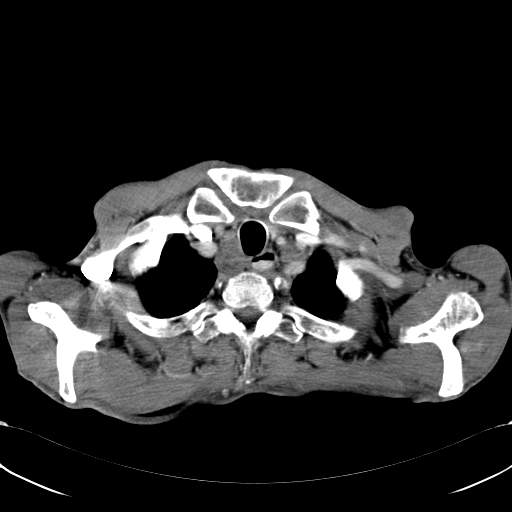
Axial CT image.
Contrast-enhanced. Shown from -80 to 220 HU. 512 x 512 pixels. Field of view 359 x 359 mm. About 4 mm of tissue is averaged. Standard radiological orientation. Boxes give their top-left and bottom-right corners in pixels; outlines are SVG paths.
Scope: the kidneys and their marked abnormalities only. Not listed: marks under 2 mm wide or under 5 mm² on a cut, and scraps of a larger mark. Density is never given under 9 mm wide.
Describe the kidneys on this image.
This slice is roughly 29 cm above the level of the kidney and shows no kidney.